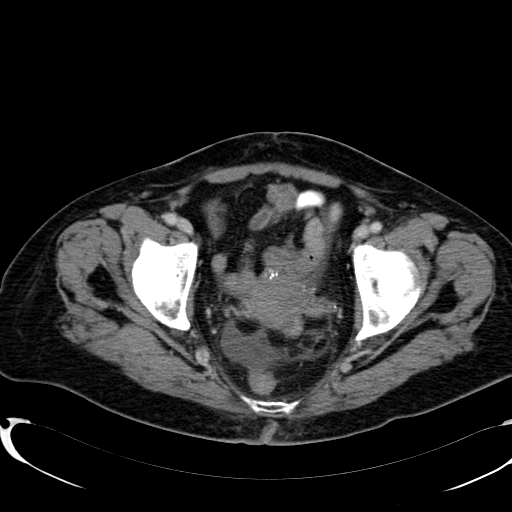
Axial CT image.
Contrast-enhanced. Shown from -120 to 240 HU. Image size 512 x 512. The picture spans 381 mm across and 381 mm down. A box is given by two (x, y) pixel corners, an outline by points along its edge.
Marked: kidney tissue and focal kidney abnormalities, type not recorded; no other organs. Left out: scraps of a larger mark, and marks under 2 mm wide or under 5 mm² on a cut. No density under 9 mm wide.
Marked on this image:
The slice lies below the level of the kidneys, by roughly 13 cm; no kidney tissue is cut.